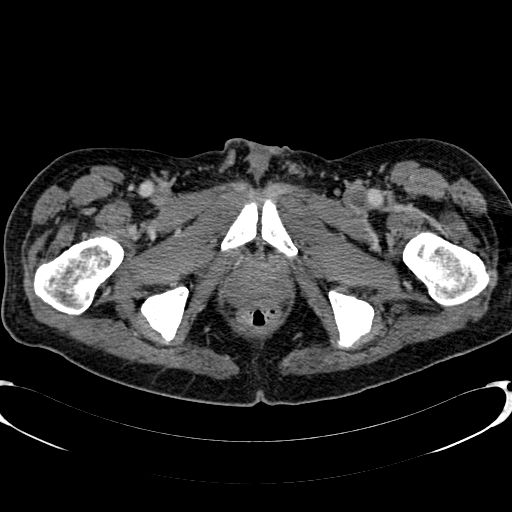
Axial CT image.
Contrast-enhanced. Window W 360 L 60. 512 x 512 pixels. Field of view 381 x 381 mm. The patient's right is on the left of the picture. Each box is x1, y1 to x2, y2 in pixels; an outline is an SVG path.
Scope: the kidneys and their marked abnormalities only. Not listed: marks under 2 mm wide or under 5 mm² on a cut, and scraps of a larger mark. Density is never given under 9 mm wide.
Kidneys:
This slice is about 23 cm below the level of the kidneys and shows no kidney.